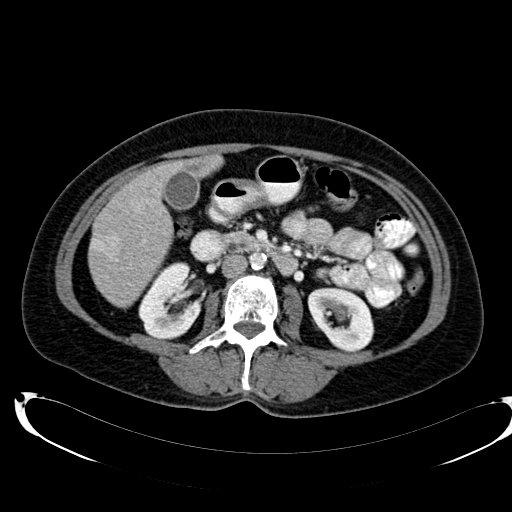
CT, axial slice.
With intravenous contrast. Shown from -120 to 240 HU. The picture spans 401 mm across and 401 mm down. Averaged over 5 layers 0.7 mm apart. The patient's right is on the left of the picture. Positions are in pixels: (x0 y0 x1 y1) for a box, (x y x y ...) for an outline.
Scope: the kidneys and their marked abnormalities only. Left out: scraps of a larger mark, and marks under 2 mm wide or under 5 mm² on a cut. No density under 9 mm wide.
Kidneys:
Right kidney tissue: outline (175 264 186 264 188 266 187 277 179 288 164 300 164 309 169 314 177 316 195 303 198 303 200 305 199 314 188 330 175 338 154 338 147 333 143 321 140 318 140 305 154 282 166 270), at the level of its middle third. Left kidney tissue: outline (318 289 345 290 361 298 365 302 371 313 372 324 374 327 373 336 367 345 359 350 351 351 341 349 338 346 331 343 324 331 317 324 309 309 309 297 315 290).
No focal abnormality is marked in either kidney on this image.